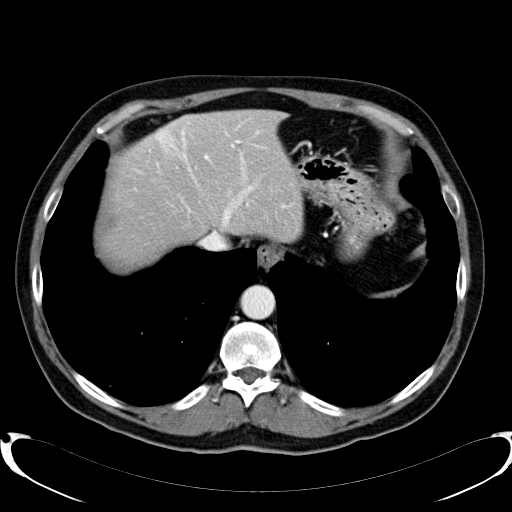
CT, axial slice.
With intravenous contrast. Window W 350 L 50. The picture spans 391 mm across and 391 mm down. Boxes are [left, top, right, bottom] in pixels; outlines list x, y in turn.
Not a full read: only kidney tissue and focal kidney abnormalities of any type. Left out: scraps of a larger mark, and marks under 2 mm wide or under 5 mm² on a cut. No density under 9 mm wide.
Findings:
This slice is roughly 6 cm above the level of the kidney and shows no kidney.